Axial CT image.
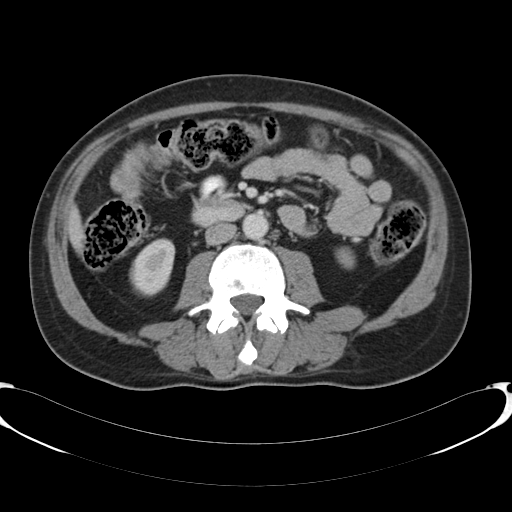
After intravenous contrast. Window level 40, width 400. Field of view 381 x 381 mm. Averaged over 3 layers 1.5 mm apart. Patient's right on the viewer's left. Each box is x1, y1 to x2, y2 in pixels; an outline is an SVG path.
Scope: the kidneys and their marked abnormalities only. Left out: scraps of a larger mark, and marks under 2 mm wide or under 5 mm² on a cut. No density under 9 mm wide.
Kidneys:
The right renal parenchyma is at x1=128 y1=237 x2=177 y2=298; the slice crosses its lower pole. Left kidney tissue: x1=334 y1=245 x2=357 y2=271, at the level of its lower pole.
No focal abnormality is marked in either kidney on this image.